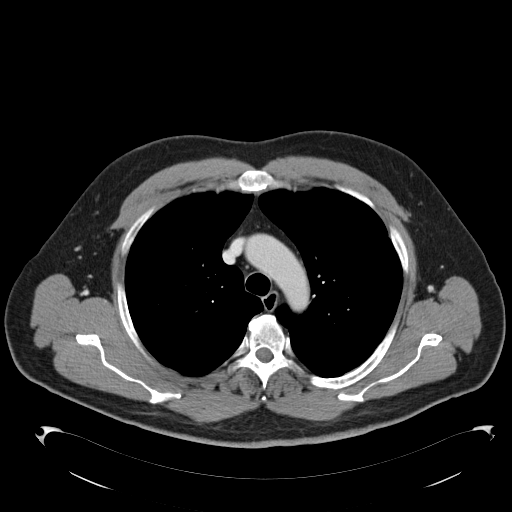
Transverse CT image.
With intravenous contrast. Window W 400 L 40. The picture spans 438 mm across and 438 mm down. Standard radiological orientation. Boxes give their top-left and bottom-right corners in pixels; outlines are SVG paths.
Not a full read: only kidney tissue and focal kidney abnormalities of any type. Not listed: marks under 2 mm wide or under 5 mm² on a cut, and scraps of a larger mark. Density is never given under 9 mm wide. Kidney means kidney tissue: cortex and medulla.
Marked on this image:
No kidney is on this slice, which lies about 21 cm above the level of the kidneys.